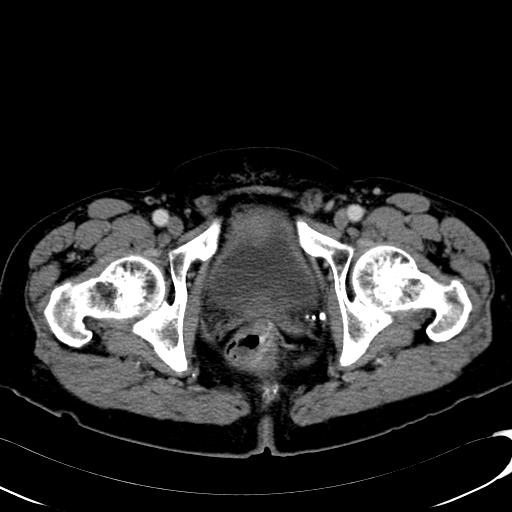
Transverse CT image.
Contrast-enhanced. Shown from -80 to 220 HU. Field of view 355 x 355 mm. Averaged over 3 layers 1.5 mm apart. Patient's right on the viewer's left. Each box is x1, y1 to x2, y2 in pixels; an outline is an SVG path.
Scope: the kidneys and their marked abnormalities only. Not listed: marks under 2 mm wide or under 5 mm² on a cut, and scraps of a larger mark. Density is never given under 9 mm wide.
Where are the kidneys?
The slice lies below the level of the kidneys, by about 17 cm; no kidney tissue is cut.
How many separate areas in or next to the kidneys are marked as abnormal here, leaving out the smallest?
None.